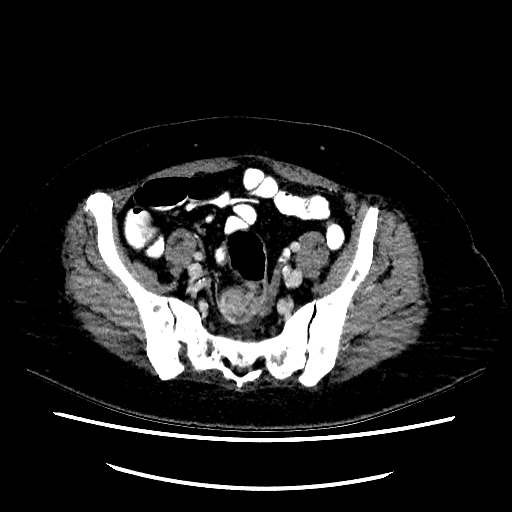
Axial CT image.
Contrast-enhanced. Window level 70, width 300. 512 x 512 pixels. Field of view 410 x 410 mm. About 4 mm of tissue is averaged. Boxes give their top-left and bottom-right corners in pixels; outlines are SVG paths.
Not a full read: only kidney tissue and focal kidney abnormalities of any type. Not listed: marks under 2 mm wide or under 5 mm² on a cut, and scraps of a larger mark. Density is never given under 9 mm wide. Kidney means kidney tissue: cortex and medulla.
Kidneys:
This slice is about 5 cm below the level of the kidneys and shows no kidney.